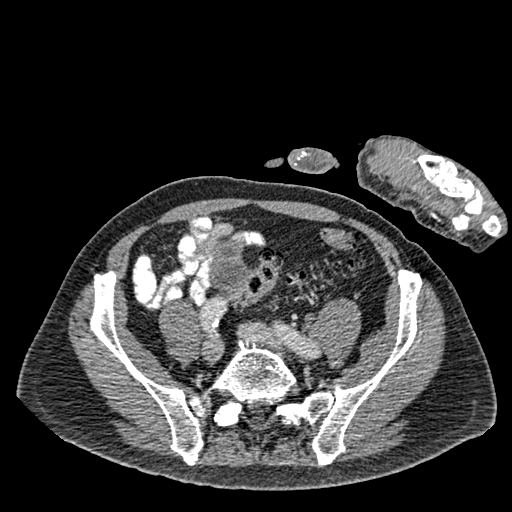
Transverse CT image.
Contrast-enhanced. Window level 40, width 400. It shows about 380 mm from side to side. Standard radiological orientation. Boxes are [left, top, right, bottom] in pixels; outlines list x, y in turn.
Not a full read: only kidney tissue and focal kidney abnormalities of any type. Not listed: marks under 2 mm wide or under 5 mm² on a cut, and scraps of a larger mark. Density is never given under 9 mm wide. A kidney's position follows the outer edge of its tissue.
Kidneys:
The slice lies below the level of the kidney, by roughly 6 cm; no kidney tissue is cut.